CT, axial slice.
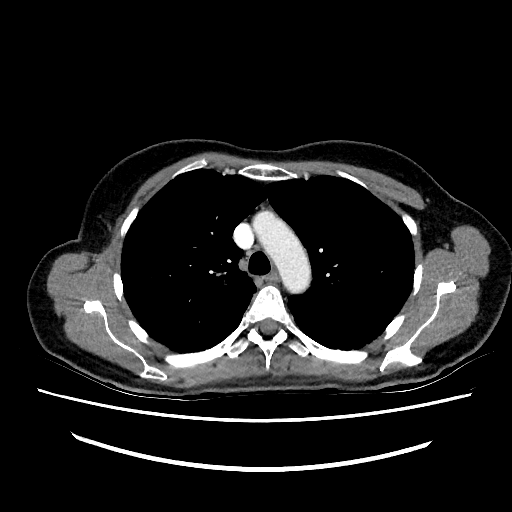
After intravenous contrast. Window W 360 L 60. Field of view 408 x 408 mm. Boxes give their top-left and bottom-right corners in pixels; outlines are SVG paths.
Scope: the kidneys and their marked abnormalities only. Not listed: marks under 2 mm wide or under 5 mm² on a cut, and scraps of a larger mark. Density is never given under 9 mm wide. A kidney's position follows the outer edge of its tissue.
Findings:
This slice is about 19 cm above the level of the kidneys and shows no kidney.